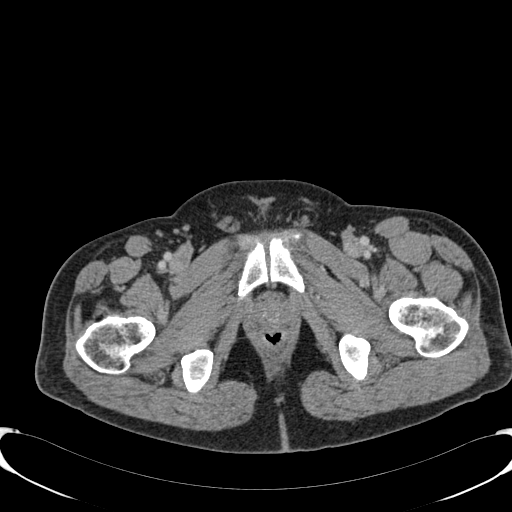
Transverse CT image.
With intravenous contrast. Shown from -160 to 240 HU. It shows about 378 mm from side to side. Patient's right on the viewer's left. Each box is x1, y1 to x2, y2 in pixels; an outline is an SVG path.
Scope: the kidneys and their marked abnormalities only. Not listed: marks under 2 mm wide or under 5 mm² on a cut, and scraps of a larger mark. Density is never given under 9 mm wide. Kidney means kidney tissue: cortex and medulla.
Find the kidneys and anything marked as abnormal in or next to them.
The slice lies below the level of the kidney, by about 18 cm; no kidney tissue is cut.